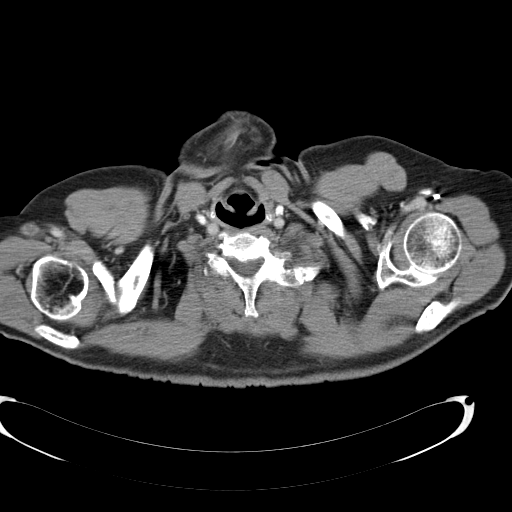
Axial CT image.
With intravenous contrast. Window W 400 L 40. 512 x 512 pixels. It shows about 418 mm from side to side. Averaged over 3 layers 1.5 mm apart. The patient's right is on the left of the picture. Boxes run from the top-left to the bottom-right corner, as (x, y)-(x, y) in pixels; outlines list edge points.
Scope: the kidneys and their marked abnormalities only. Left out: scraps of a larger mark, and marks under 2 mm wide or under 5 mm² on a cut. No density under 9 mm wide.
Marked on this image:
The slice lies above the level of the kidneys, by roughly 28 cm; no kidney tissue is cut.